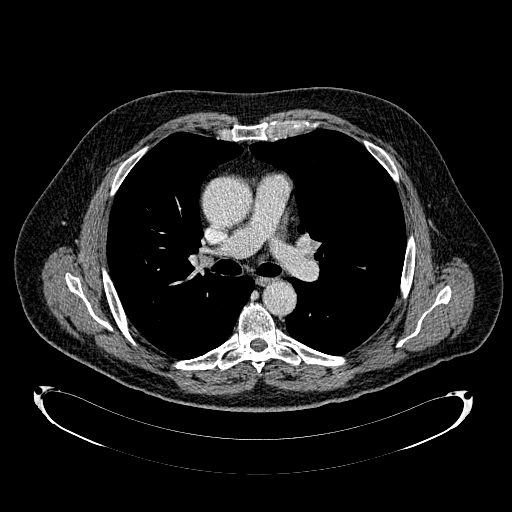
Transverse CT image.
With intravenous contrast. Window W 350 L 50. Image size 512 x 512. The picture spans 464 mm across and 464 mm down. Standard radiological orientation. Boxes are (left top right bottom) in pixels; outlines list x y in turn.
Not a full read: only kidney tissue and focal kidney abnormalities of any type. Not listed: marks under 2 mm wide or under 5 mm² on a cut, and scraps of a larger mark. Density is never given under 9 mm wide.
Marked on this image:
This slice is about 16 cm above the level of the kidneys and shows no kidney.